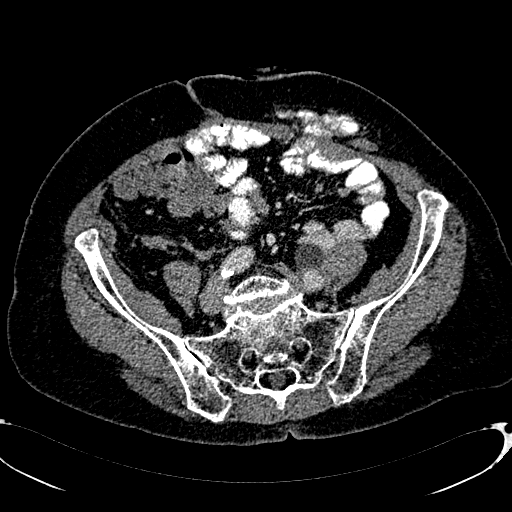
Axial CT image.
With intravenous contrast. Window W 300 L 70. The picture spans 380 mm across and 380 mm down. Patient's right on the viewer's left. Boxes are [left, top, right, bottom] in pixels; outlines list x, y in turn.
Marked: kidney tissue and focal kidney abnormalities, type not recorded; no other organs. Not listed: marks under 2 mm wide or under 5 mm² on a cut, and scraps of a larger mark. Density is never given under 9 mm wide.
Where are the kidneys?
No kidney is on this slice, which lies about 3 cm below the level of the kidneys.
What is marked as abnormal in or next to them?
None.